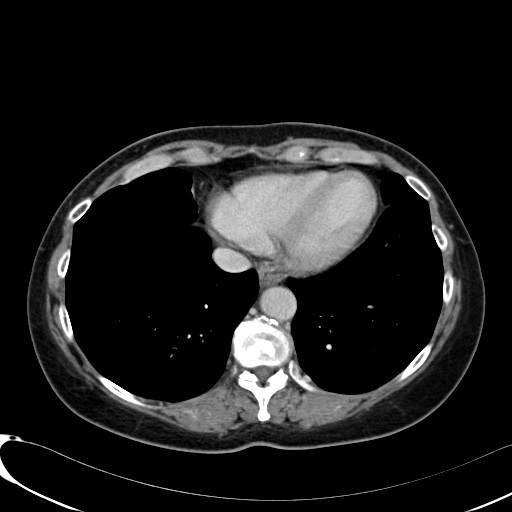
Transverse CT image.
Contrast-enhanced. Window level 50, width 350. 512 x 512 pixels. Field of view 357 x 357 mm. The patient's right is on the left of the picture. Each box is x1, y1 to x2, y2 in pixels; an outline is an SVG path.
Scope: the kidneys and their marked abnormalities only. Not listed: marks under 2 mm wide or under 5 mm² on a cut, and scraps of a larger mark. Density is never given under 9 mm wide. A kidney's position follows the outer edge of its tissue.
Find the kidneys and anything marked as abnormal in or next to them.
This slice is about 6 cm above the level of the kidneys and shows no kidney.